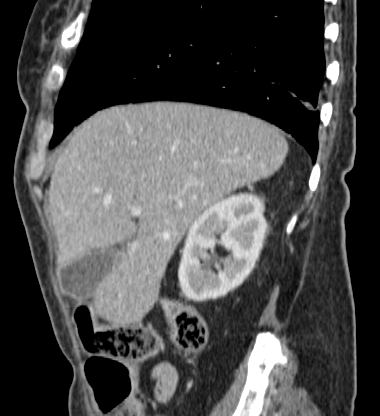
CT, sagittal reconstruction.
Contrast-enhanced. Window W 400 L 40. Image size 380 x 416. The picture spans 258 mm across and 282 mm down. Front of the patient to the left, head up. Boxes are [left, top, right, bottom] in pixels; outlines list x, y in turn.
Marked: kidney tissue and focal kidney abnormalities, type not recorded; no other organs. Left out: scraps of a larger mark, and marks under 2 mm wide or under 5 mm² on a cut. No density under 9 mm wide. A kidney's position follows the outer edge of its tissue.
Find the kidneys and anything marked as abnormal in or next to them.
Right kidney tissue: outline [240, 195, 252, 195, 254, 197, 258, 197, 261, 199, 264, 204, 264, 216, 268, 221, 268, 230, 265, 234, 264, 243, 262, 245, 262, 252, 259, 254, 255, 268, 251, 272, 249, 277, 238, 288, 235, 288, 233, 292, 230, 292, 227, 296, 222, 297, 216, 301, 205, 301, 203, 303, 188, 301, 183, 296, 178, 272, 183, 257, 184, 246, 189, 235, 189, 230, 193, 225, 193, 222, 200, 215, 200, 213, 209, 208, 212, 204, 224, 201, 231, 197, 238, 197].
The right kidney shows no marked focal abnormality here.